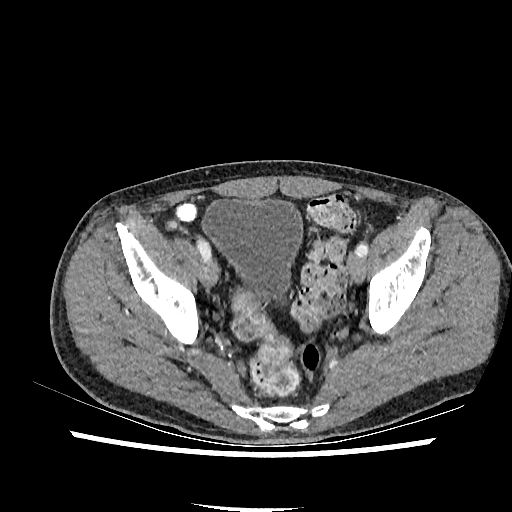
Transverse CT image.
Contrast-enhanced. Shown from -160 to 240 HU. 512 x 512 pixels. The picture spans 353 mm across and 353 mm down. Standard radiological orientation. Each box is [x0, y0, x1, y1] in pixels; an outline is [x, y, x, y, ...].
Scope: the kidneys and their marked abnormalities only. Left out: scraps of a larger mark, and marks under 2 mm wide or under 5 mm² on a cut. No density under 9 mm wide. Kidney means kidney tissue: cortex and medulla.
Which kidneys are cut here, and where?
This slice is about 14 cm below the level of the kidneys and shows no kidney.
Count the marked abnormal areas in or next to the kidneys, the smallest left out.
None.